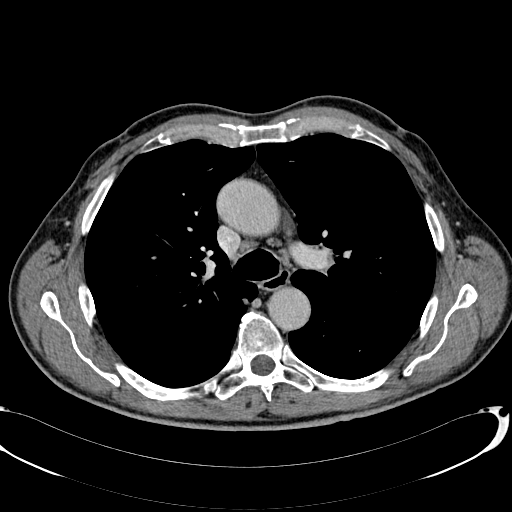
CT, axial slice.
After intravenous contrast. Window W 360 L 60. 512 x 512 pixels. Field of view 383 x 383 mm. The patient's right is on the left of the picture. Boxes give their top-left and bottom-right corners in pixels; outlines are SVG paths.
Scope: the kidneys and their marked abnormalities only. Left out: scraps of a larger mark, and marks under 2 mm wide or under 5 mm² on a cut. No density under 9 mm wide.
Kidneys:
No kidney is on this slice, which lies roughly 20 cm above the level of the kidneys.